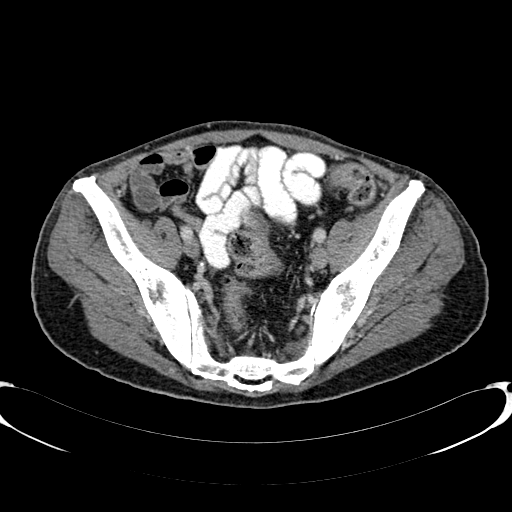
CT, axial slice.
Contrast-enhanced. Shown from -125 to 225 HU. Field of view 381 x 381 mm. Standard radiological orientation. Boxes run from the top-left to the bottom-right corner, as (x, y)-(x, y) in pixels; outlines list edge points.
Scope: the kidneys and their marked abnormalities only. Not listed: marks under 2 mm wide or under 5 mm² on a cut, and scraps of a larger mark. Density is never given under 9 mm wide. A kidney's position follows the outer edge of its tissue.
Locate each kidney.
This slice is roughly 12 cm below the level of the kidneys and shows no kidney.
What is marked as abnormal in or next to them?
None.